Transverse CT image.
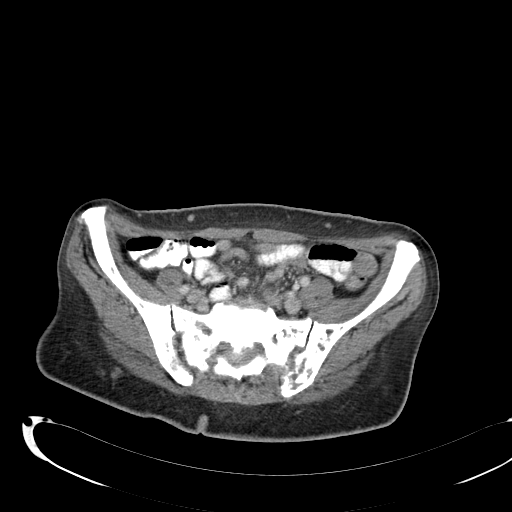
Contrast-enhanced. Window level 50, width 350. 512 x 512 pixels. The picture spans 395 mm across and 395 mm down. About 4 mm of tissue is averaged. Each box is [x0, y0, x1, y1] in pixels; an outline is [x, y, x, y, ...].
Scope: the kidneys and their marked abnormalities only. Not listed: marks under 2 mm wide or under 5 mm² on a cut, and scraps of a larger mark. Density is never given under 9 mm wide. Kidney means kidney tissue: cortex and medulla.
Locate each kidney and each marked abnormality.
The slice lies below the level of the kidneys, by about 5 cm; no kidney tissue is cut.